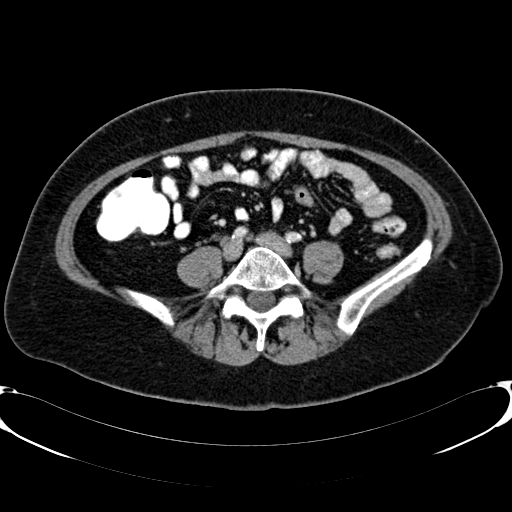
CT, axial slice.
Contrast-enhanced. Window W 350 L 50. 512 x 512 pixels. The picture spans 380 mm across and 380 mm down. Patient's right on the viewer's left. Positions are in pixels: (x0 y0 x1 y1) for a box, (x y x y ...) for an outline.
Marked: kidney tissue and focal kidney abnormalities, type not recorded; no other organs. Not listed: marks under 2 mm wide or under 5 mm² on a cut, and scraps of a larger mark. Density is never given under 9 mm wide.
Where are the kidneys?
No kidney is on this slice, which lies less than 3 cm below the level of the kidney.
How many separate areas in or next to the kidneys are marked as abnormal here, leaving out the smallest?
None.